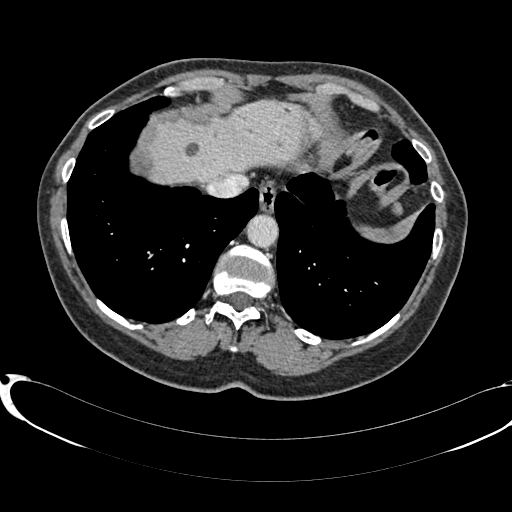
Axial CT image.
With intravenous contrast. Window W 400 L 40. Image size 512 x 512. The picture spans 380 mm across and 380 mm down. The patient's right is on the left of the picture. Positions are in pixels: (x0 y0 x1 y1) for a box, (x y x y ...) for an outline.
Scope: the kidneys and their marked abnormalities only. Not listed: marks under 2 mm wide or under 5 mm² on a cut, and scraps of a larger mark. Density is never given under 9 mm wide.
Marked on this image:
This slice is about 6 cm above the level of the kidneys and shows no kidney.